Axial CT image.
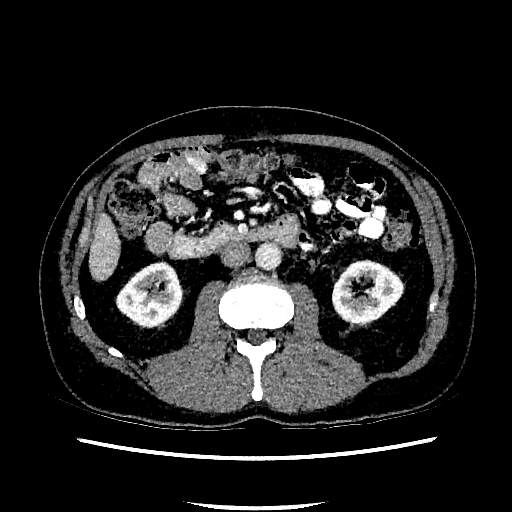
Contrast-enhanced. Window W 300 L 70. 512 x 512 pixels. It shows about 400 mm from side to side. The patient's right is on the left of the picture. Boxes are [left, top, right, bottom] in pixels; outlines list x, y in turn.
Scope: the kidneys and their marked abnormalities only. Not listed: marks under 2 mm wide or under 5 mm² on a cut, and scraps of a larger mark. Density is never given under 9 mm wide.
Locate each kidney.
The right renal parenchyma is at [114, 260, 184, 330]; the slice crosses its lower pole. Left kidney tissue: [331, 258, 405, 327].
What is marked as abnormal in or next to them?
No focal abnormality is marked in either kidney on this image.